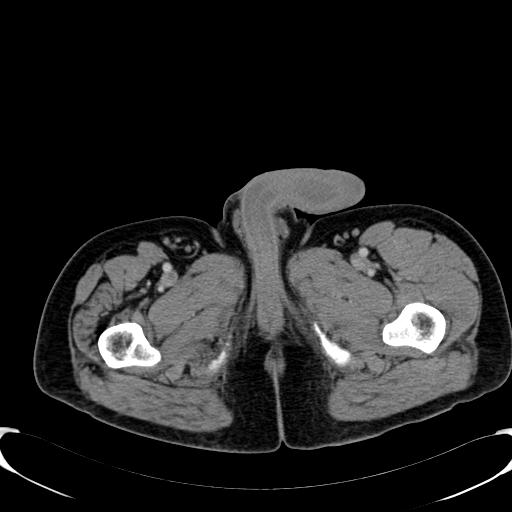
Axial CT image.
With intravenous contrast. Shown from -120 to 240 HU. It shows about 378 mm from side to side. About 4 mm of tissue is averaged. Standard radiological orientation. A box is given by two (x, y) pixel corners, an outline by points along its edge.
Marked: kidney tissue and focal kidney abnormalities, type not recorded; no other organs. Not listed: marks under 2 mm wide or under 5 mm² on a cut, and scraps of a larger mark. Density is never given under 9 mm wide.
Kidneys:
The slice lies below the level of the kidney, by roughly 21 cm; no kidney tissue is cut.